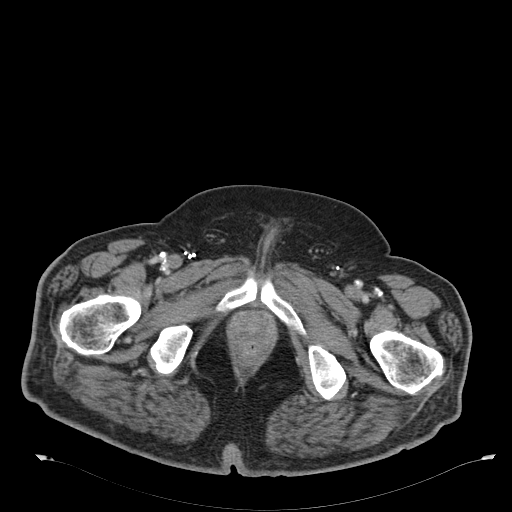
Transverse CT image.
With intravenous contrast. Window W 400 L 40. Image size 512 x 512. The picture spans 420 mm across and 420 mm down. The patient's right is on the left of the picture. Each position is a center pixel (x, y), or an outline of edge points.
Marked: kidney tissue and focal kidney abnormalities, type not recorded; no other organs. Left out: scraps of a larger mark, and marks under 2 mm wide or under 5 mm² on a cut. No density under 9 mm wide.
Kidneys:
No kidney is on this slice, which lies roughly 23 cm below the level of the kidneys.